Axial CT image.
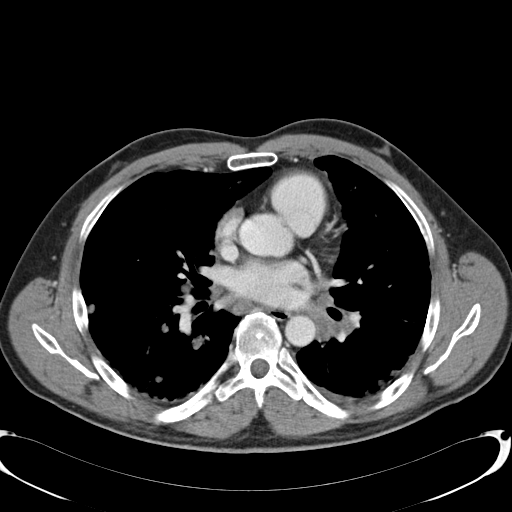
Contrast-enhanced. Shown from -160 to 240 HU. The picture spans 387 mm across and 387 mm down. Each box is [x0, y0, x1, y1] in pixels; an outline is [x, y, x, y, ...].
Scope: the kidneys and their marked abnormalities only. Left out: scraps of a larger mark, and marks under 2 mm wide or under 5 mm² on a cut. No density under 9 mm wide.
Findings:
This slice is about 12 cm above the level of the kidney and shows no kidney.